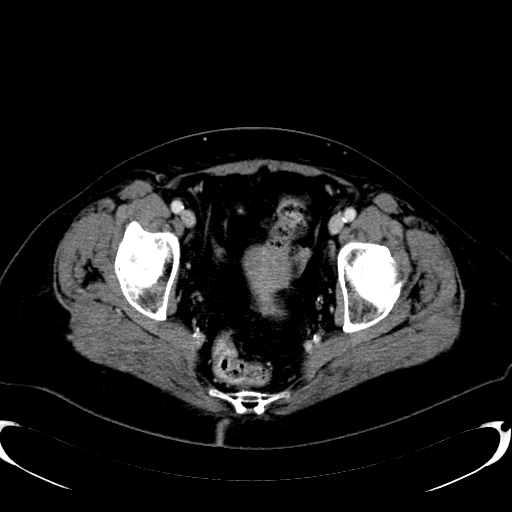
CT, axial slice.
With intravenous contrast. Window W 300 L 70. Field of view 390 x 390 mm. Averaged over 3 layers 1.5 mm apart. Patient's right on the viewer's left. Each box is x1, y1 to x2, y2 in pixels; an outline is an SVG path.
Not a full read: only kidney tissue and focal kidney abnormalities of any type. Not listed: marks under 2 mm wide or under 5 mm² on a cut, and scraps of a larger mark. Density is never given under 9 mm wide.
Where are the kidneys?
This slice is roughly 14 cm below the level of the kidney and shows no kidney.
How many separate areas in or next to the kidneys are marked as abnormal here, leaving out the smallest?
None.